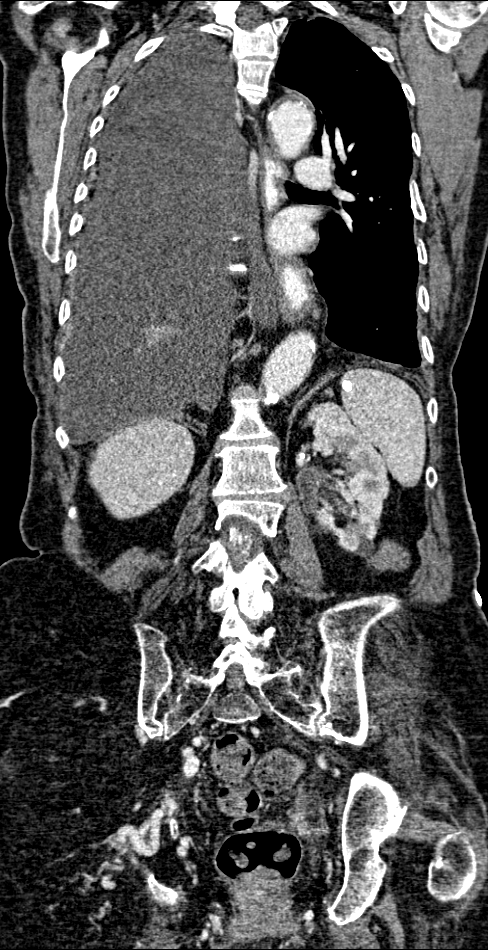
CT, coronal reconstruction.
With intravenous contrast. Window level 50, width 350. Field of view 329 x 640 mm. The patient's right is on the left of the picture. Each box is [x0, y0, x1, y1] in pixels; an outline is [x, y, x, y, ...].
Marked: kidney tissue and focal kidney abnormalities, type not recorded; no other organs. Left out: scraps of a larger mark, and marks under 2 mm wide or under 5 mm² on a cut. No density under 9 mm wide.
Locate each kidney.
The right kidney is absent. Left kidney tissue: outline [326, 403, 333, 403, 338, 406, 344, 413, 350, 424, 360, 431, 361, 438, 367, 441, 377, 451, 385, 465, 386, 477, 389, 483, 389, 492, 384, 502, 383, 511, 377, 525, 377, 531, 374, 540, 373, 541, 368, 539, 366, 535, 361, 535, 359, 537, 360, 542, 354, 553, 347, 551, 340, 545, 336, 534, 329, 525, 321, 520, 320, 516, 324, 512, 331, 513, 335, 516, 337, 525, 339, 527, 347, 527, 356, 518, 356, 512, 344, 506, 344, 493, 349, 490, 349, 483, 347, 480, 349, 473, 344, 467, 344, 464, 349, 459, 345, 454, 340, 454, 336, 451, 330, 451, 324, 445, 321, 444, 319, 440, 315, 437, 315, 421, 313, 419, 313, 413, 319, 406, 324, 405].
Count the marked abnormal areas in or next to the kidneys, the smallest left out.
One.
- 15 x 14 mm focal abnormality of the left kidney, lateral lower pole, at [354, 534, 376, 558]; average density 5 HU, near water density.